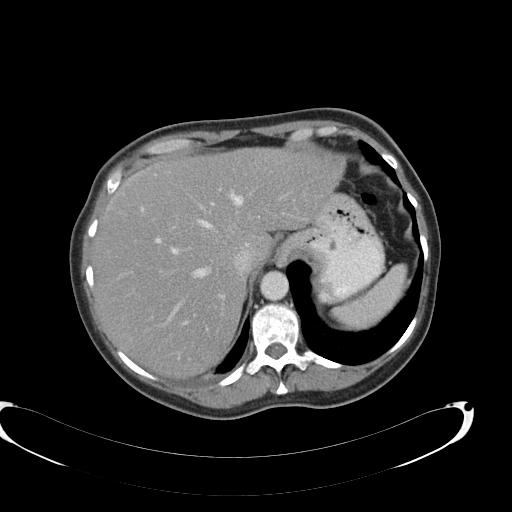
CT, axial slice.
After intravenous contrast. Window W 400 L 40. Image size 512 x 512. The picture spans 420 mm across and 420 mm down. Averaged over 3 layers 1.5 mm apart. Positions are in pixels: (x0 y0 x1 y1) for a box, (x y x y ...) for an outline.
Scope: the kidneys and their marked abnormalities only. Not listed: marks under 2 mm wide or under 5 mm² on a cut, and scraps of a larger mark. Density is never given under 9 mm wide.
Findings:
This slice is less than 3 cm above the level of the kidneys and shows no kidney.